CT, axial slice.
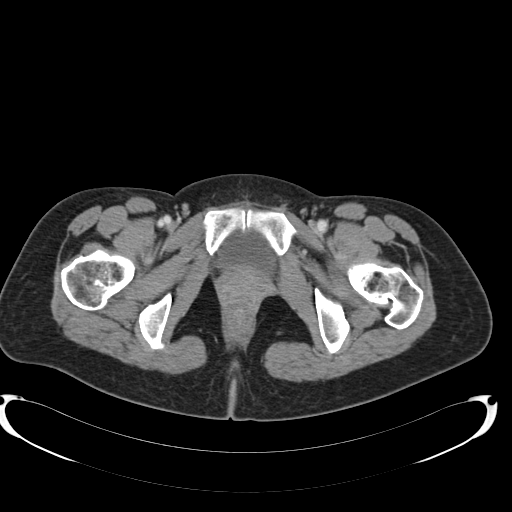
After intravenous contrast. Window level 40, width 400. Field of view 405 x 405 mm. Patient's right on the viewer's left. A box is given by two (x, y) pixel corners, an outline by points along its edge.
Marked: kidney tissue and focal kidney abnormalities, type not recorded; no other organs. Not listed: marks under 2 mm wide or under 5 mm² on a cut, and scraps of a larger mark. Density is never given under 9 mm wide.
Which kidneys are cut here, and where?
The slice lies below the level of the kidney, by about 20 cm; no kidney tissue is cut.
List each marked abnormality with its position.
None.